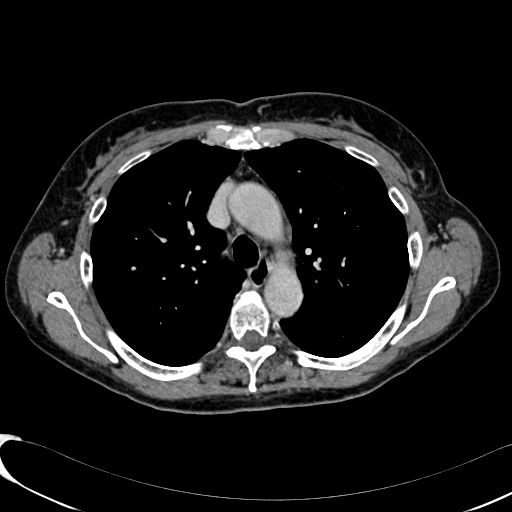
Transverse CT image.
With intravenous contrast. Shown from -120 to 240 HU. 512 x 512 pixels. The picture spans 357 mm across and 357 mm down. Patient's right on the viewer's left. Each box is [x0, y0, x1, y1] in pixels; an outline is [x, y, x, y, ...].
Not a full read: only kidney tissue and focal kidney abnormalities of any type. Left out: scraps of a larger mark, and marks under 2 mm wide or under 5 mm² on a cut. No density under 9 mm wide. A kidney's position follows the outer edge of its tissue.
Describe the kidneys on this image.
No kidney is on this slice, which lies about 18 cm above the level of the kidneys.